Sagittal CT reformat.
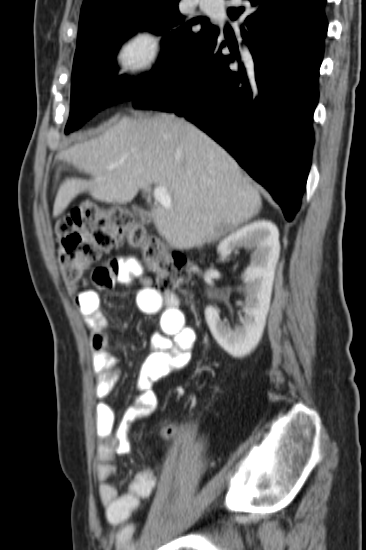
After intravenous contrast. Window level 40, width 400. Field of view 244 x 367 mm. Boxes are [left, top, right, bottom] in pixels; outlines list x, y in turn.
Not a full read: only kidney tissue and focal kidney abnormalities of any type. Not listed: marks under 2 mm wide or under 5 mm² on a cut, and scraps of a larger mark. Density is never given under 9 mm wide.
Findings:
Right kidney tissue: outline [258, 220, 272, 222, 277, 227, 279, 231, 280, 255, 270, 298, 270, 306, 267, 315, 267, 320, 261, 340, 251, 354, 241, 359, 236, 359, 228, 355, 214, 341, 214, 338, 207, 324, 206, 314, 208, 308, 213, 306, 219, 310, 220, 317, 222, 319, 226, 319, 231, 325, 239, 321, 243, 309, 244, 274, 250, 261, 251, 253, 247, 249, 237, 249, 228, 255, 223, 256, 219, 253, 218, 247, 220, 242, 233, 231, 236, 231, 241, 227].
No focal abnormality is marked in the right kidney on this image.